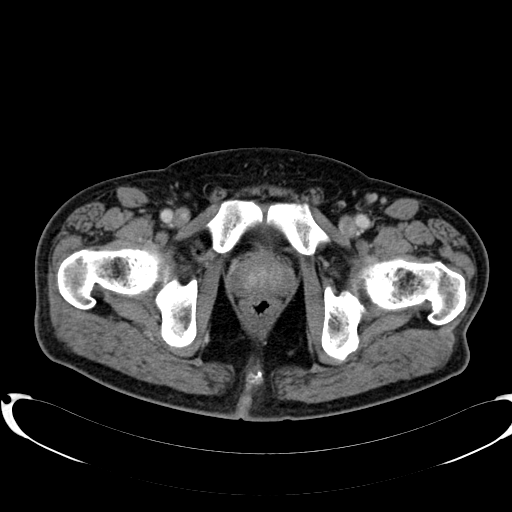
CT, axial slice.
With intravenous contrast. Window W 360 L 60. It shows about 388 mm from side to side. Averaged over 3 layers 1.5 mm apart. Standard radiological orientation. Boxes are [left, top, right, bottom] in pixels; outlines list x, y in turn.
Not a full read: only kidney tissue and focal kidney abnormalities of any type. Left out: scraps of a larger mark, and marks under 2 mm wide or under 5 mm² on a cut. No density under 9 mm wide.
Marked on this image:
This slice is about 17 cm below the level of the kidneys and shows no kidney.